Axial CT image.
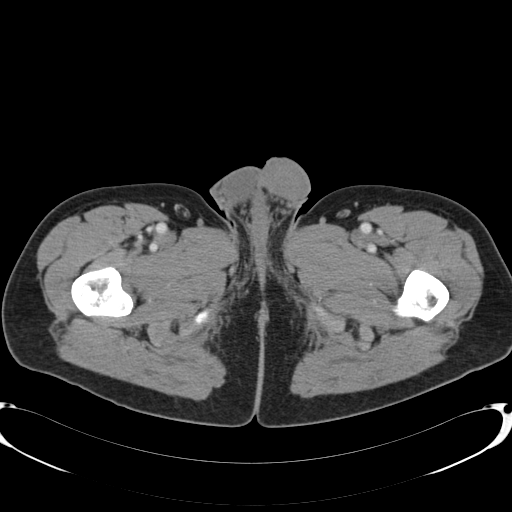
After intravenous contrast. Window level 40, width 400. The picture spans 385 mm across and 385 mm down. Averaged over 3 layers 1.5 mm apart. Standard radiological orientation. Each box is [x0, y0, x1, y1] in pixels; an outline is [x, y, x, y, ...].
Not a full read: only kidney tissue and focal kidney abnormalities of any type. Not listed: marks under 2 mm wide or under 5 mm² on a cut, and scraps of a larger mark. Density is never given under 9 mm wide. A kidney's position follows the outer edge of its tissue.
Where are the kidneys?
The slice lies below the level of the kidneys, by about 23 cm; no kidney tissue is cut.
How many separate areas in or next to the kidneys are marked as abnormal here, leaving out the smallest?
None.